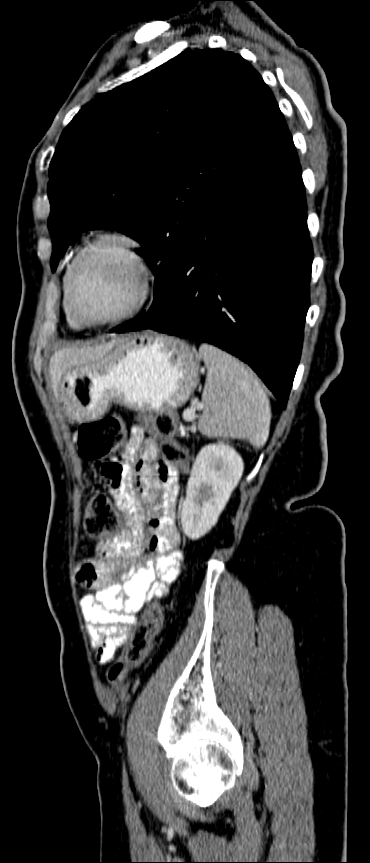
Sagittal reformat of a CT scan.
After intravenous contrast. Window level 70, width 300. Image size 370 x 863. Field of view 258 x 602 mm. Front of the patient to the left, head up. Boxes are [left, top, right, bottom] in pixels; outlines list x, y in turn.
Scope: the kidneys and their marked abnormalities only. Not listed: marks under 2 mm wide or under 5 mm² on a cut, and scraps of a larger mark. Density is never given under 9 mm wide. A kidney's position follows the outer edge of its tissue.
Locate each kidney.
Left kidney [179, 441, 245, 542].
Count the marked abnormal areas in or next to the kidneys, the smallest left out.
None.
No focal lesion is recorded in the left kidney on this cut.